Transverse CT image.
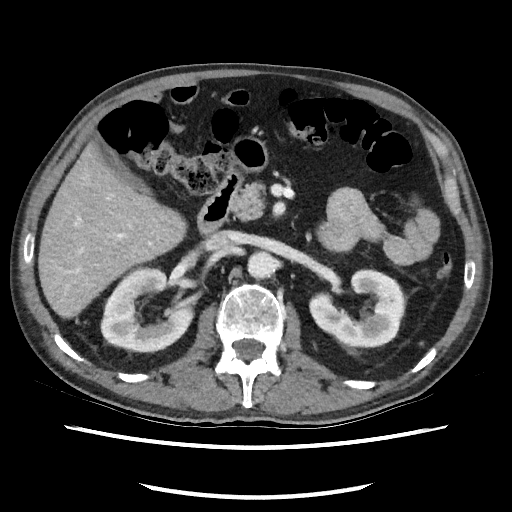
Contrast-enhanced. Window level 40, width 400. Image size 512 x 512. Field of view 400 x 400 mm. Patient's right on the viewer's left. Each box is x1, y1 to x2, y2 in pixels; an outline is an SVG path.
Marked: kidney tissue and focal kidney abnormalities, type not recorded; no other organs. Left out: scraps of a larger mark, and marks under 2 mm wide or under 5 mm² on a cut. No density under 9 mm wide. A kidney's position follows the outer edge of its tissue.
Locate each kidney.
Right kidney tissue: outline M140 269L160 270L165 275V287L152 289L151 291L144 292L140 296H138L134 301V316L136 317V322L139 325L146 326L151 324L155 325L162 323L163 321L168 319L172 311L176 310L182 304V302L188 300L189 298H192L195 302L192 304L193 317L191 323L187 327L186 332L181 335L175 342L160 350L136 351L134 349H125L123 347L118 346L117 344H110L108 340L104 337V334L102 333L101 324L102 320L104 319L105 305L109 297L113 293L115 288L122 282L125 276L132 273L133 271Z, at the level of its mid portion. Left kidney tissue: outline M358 270L379 271L380 273L396 280L403 292L404 311L401 321L399 322L398 332L396 337L390 342L384 344L383 346L349 347L346 344L340 342L334 335L325 332L323 329H321L316 324L314 317L312 316L310 311V302L312 298L316 294L326 293L329 294L334 306L337 307L344 315H347L350 319L354 321L364 320L366 317L373 314L374 307L376 302L378 301V299L373 294L356 293L353 291L351 279L352 275Z; the slice crosses its mid portion.
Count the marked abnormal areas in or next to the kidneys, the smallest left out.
None to list on this cut.
No focal abnormality is marked in the right kidney on this image.